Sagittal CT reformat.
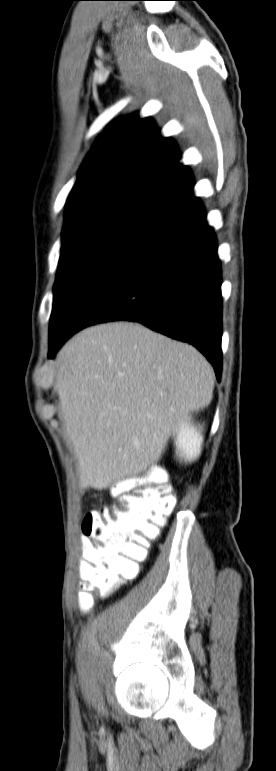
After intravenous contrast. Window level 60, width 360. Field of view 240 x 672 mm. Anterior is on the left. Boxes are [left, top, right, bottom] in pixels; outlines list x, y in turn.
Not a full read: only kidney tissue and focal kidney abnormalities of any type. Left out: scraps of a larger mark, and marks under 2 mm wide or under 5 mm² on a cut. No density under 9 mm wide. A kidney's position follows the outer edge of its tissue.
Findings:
Right kidney tissue: [170, 418, 206, 465].
The right kidney shows no marked focal abnormality here.